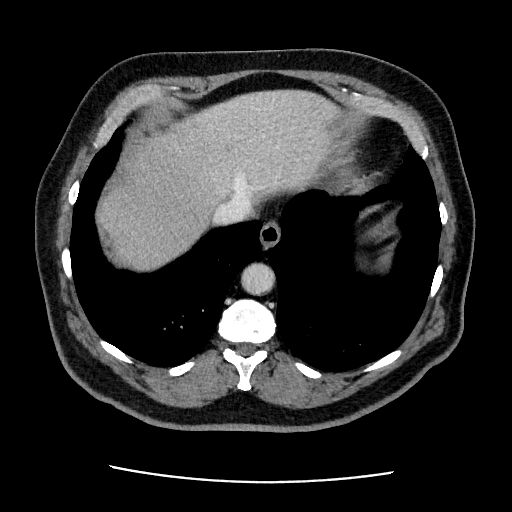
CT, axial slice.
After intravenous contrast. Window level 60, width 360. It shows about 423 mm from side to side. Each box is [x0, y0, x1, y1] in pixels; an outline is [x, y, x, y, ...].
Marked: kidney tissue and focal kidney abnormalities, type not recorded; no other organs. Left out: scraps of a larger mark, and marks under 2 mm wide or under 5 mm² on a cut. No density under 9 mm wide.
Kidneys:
This slice is roughly 5 cm above the level of the kidneys and shows no kidney.